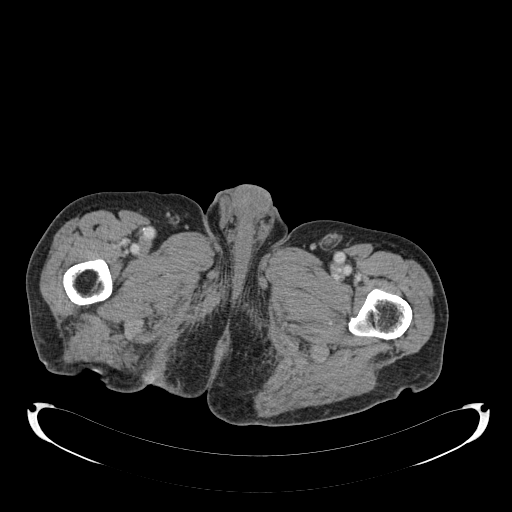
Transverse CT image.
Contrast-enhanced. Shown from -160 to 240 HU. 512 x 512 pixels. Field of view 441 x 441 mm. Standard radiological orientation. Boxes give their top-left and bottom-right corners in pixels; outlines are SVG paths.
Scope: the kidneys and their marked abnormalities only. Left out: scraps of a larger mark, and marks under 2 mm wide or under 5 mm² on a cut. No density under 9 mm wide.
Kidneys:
This slice is about 21 cm below the level of the kidneys and shows no kidney.